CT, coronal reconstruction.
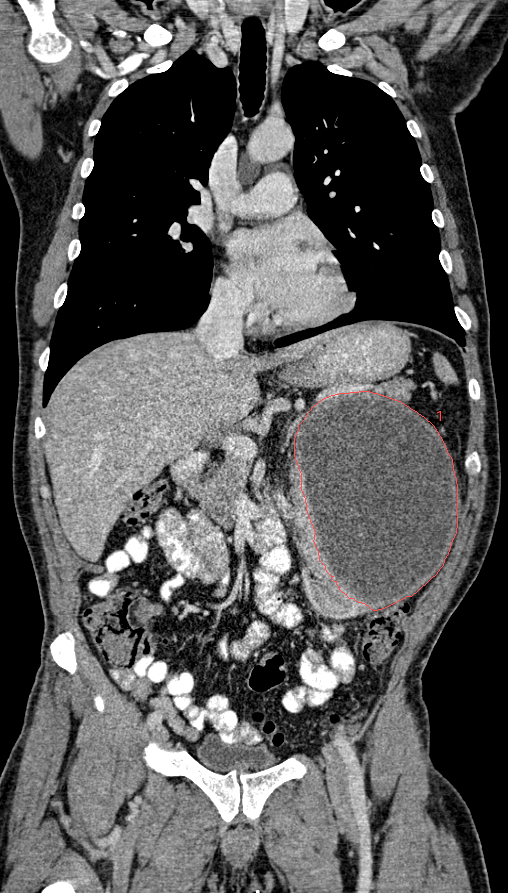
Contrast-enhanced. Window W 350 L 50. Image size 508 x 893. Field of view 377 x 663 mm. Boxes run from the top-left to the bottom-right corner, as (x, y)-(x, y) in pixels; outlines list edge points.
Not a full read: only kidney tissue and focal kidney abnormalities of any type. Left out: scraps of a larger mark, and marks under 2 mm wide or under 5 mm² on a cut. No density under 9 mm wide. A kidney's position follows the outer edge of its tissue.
No right kidney on this image. Left kidney tissue: outline (295, 454) (303, 473) (303, 490) (307, 498) (309, 513) (317, 531) (315, 541) (320, 550) (321, 560) (327, 566) (329, 572) (332, 575) (336, 576) (334, 579) (339, 582) (338, 584) (342, 586) (341, 589) (343, 591) (348, 593) (350, 597) (355, 597) (357, 600) (361, 600) (367, 603) (373, 603) (374, 605) (371, 607) (373, 610) (372, 611) (352, 619) (331, 619) (321, 614) (312, 606) (305, 592) (298, 551) (297, 524) (290, 506) (292, 492) (290, 482) (291, 459).
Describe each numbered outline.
1. 161 by 113 mm focal abnormality of the left kidney, attenuation near 15 HU, lower than the kidney tissue beside it (about 90 HU).